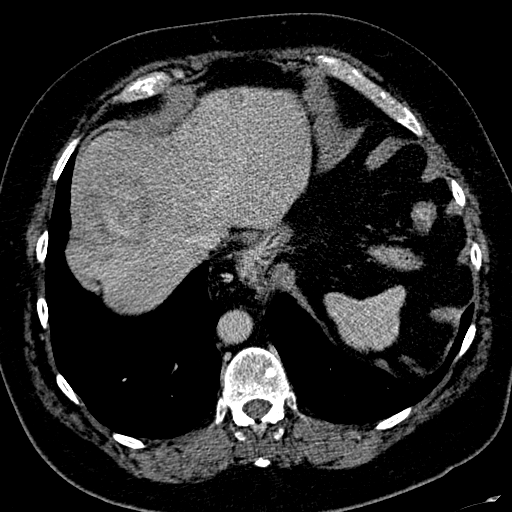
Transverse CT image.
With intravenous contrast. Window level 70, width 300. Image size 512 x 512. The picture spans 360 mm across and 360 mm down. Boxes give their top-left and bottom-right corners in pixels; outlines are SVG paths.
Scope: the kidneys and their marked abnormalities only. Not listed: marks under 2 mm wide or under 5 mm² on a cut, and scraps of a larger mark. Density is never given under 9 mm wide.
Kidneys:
No kidney is on this slice, which lies about 4 cm above the level of the kidneys.